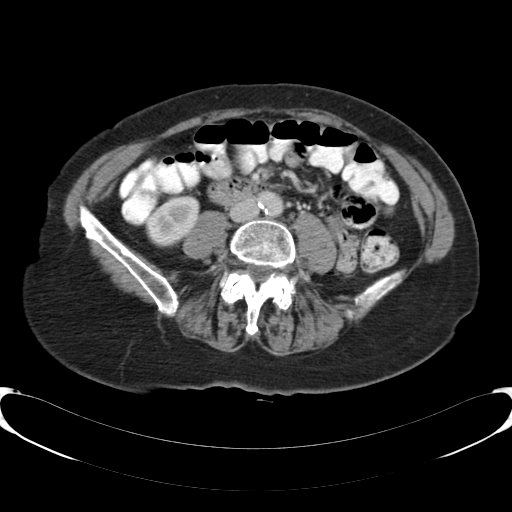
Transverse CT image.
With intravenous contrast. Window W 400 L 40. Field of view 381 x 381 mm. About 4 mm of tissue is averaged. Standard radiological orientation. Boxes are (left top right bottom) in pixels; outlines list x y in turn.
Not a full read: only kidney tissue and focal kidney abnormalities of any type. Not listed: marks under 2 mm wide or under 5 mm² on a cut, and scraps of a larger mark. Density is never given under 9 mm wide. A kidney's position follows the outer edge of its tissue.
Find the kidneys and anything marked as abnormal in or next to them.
The right renal parenchyma is at (146 195 200 247); the slice crosses its lower third. The left kidney is not seen on this cut.
No abnormality is recorded in the right kidney on this cut.